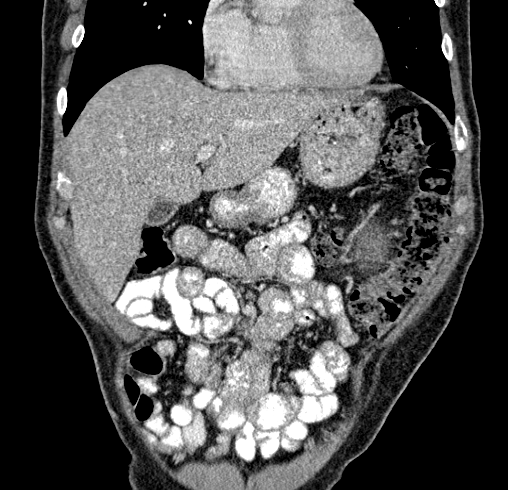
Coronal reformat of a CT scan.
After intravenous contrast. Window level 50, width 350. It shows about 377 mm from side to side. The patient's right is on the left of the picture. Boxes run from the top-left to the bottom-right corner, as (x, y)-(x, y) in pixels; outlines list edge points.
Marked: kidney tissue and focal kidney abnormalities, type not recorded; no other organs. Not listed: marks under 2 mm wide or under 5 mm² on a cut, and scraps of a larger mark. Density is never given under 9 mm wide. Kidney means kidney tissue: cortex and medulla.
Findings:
No right kidney on this image. Left kidney tissue: outline (357, 239) (364, 248) (369, 251) (384, 251) (383, 256) (377, 260) (372, 260) (371, 261) (362, 261) (357, 259) (355, 256) (355, 240).
The left kidney has a lesion of 2.3 x 1.8 cm, at (356, 227)-(386, 253); mean about 35 HU, similar to the adjacent parenchyma (30 HU).